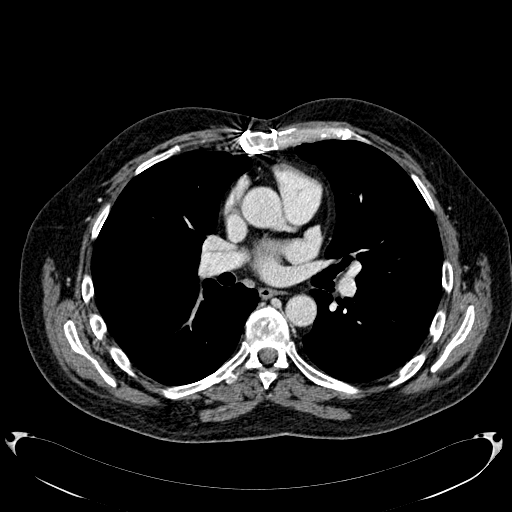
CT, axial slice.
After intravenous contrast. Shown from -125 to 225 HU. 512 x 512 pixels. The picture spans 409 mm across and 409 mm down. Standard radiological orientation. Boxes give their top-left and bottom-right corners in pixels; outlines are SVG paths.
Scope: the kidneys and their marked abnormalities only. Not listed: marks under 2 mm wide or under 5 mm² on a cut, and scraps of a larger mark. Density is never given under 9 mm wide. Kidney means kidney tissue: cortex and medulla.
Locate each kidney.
The slice lies above the level of the kidneys, by roughly 12 cm; no kidney tissue is cut.
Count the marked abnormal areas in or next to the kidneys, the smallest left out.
None.